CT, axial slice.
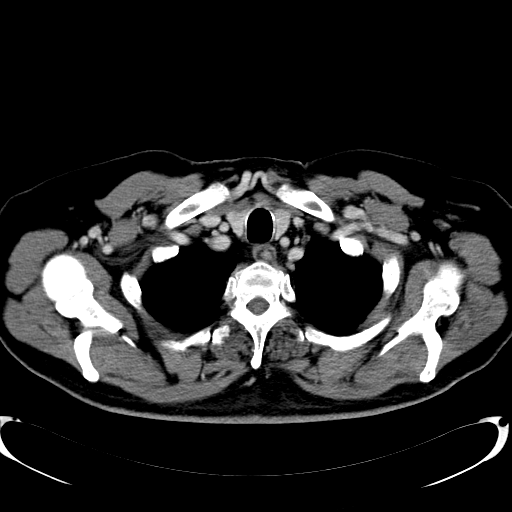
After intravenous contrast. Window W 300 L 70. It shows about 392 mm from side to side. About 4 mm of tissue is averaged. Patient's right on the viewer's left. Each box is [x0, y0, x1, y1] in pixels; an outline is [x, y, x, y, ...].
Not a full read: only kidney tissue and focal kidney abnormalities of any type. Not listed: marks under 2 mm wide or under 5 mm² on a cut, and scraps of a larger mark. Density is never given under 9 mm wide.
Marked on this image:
No kidney is on this slice, which lies roughly 25 cm above the level of the kidneys.